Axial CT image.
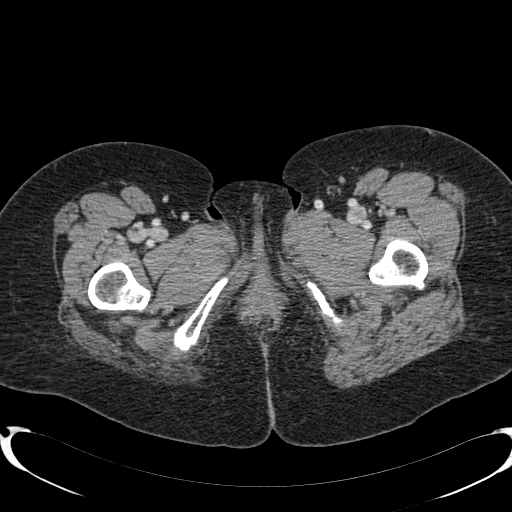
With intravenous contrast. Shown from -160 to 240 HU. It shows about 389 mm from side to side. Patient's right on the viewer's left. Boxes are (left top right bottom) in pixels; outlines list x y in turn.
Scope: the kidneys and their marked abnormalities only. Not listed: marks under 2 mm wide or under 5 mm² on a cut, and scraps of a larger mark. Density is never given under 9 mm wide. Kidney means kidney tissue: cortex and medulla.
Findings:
This slice is about 24 cm below the level of the kidneys and shows no kidney.